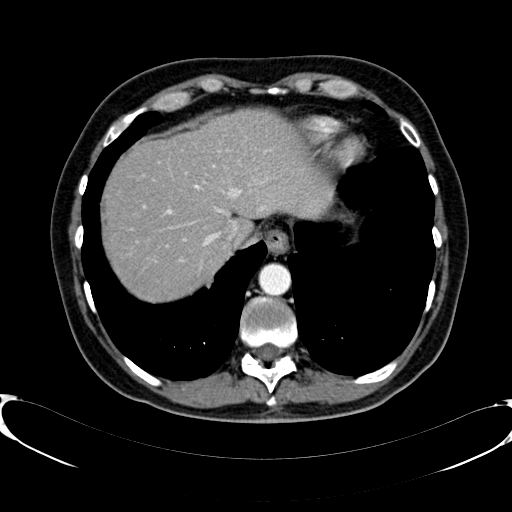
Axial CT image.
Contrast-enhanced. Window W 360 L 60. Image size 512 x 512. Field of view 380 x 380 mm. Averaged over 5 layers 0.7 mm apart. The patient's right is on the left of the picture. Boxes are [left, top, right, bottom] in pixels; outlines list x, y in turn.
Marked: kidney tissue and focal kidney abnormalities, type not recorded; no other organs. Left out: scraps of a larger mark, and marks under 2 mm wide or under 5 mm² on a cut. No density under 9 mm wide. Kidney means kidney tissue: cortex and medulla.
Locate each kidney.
The slice lies above the level of the kidneys, by roughly 6 cm; no kidney tissue is cut.
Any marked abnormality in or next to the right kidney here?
No.
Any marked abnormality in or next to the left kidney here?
No.